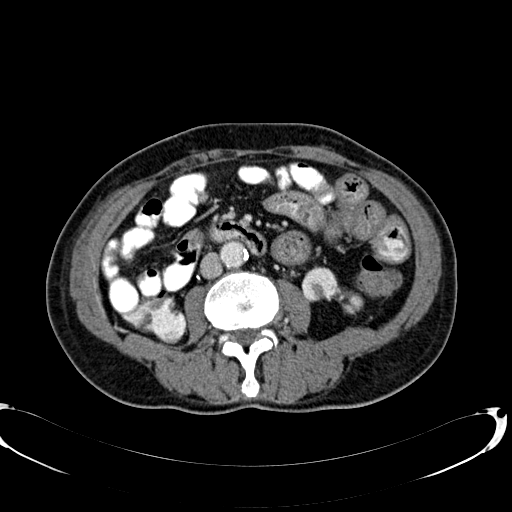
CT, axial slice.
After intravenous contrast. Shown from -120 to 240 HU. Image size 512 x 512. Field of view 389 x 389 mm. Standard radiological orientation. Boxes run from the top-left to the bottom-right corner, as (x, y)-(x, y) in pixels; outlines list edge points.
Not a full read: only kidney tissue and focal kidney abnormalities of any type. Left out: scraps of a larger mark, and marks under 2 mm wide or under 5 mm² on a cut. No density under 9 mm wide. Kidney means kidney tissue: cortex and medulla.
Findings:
No right kidney on this image. Left kidney tissue: in two parts, outline (316, 267) (324, 267) (325, 269) (328, 269) (333, 272) (333, 274) (336, 276) (338, 287) (340, 288) (340, 292) (338, 295) (333, 296) (330, 299) (322, 299) (317, 301) (309, 300) (304, 295) (304, 292) (302, 290) (302, 282) (304, 281) (305, 275) (309, 271) (315, 269) and outline (351, 294) (358, 295) (361, 297) (362, 307) (358, 309) (357, 311) (347, 312) (344, 305) (347, 304) (350, 301) (350, 295); the slice crosses its lower pole.